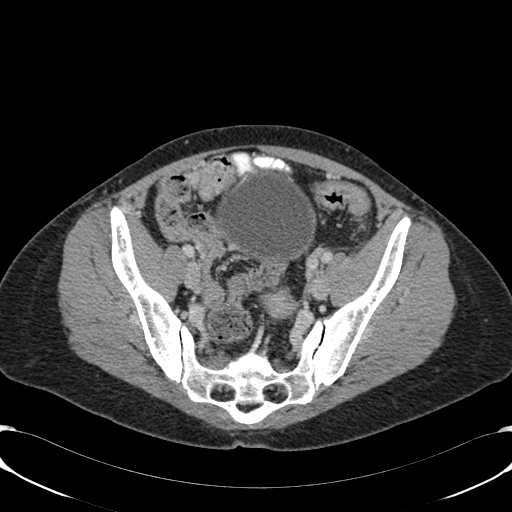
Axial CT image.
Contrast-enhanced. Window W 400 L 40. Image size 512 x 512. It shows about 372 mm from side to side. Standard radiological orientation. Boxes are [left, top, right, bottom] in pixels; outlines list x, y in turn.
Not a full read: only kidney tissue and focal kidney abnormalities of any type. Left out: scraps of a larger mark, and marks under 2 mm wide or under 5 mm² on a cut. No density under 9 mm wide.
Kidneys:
The slice lies below the level of the kidneys, by roughly 9 cm; no kidney tissue is cut.